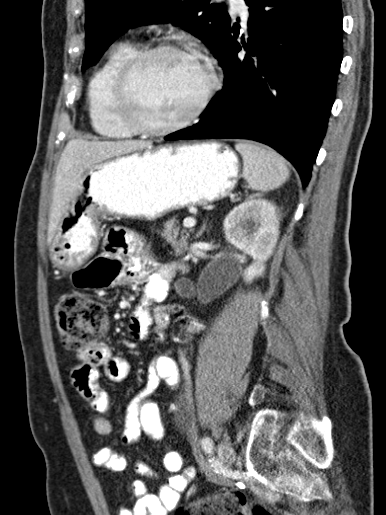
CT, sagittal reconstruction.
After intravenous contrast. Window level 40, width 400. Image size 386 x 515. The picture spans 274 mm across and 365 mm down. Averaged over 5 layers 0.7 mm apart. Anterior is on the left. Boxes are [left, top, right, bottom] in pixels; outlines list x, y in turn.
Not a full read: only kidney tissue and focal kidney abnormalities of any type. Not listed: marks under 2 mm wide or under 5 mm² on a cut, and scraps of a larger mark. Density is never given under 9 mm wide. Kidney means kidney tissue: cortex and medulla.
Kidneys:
The left renal parenchyma is at [221, 197, 281, 285].
The left kidney shows no marked focal lesion here.